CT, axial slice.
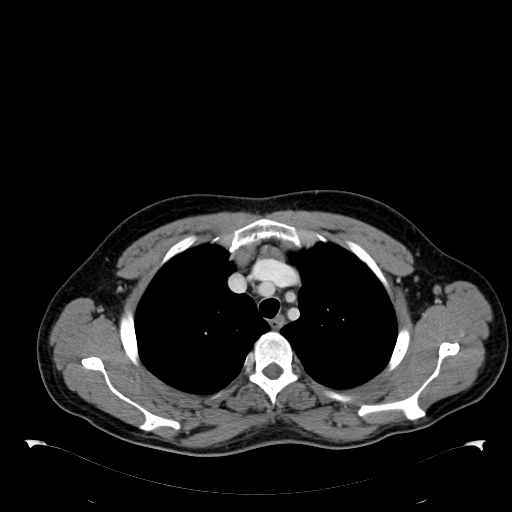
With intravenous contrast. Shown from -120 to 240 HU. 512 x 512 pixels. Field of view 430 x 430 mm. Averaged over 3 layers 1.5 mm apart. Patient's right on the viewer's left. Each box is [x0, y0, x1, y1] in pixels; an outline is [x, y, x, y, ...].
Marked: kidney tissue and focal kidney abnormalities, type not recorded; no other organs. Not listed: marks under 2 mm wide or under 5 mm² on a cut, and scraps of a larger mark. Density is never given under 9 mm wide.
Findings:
The slice lies above the level of the kidneys, by roughly 22 cm; no kidney tissue is cut.